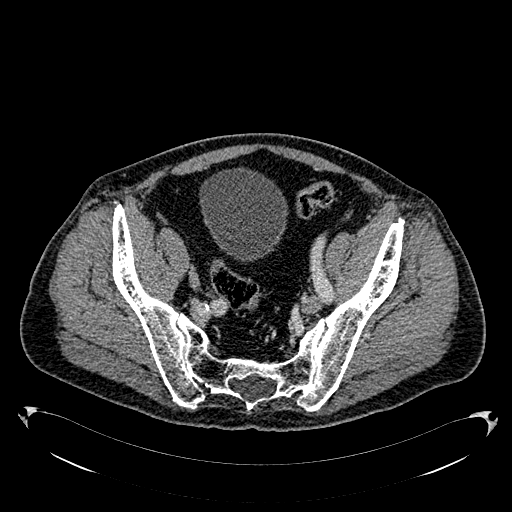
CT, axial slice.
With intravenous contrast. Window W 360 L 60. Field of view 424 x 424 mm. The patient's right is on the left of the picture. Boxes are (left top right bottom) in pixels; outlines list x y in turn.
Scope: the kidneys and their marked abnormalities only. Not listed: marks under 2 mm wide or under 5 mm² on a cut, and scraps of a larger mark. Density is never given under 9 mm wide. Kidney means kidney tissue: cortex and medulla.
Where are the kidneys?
The slice lies below the level of the kidney, by roughly 11 cm; no kidney tissue is cut.
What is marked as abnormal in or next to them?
None.